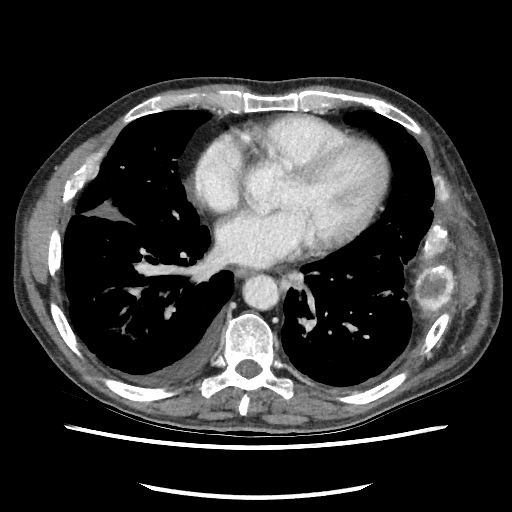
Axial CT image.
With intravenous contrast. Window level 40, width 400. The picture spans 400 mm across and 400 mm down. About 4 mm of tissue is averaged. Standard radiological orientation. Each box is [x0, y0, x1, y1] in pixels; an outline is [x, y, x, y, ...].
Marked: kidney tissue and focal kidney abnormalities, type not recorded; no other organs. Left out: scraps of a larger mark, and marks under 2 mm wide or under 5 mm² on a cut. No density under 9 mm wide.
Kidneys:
The slice lies above the level of the kidneys, by about 8 cm; no kidney tissue is cut.